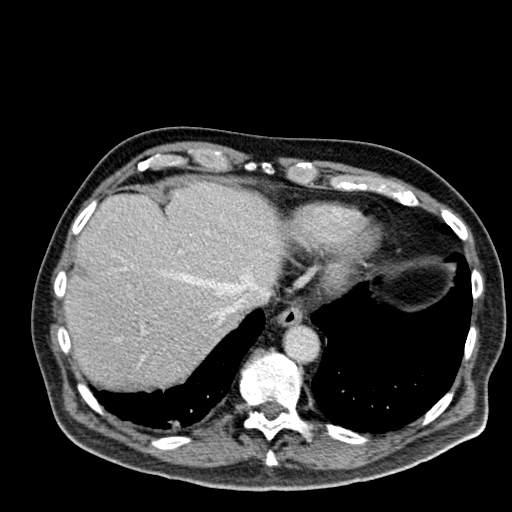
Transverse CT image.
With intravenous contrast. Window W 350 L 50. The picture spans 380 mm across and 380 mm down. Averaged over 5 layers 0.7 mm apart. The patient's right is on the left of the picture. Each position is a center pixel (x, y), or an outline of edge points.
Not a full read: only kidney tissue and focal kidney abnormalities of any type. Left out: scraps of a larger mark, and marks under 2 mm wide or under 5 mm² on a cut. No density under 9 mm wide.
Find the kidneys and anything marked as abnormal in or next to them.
No kidney is on this slice, which lies about 6 cm above the level of the kidney.